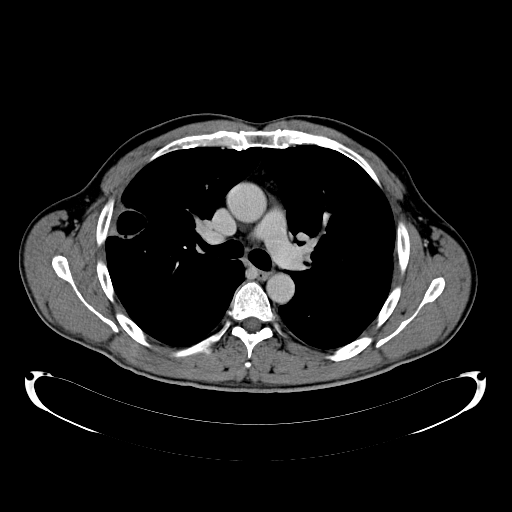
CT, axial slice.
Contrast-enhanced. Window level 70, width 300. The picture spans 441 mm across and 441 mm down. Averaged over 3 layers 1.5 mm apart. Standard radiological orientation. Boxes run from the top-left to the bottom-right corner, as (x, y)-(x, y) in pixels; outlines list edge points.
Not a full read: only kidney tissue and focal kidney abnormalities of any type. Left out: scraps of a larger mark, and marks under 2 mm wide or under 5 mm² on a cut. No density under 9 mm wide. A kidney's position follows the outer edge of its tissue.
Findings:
The slice lies above the level of the kidneys, by roughly 18 cm; no kidney tissue is cut.